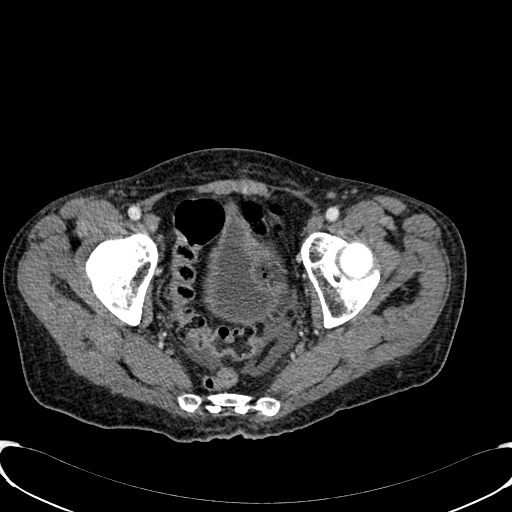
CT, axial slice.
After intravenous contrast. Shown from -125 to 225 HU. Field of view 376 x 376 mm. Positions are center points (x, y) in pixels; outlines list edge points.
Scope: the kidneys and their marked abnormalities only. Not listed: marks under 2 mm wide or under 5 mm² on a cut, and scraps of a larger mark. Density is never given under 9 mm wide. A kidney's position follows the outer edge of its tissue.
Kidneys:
No kidney is on this slice, which lies about 14 cm below the level of the kidneys.